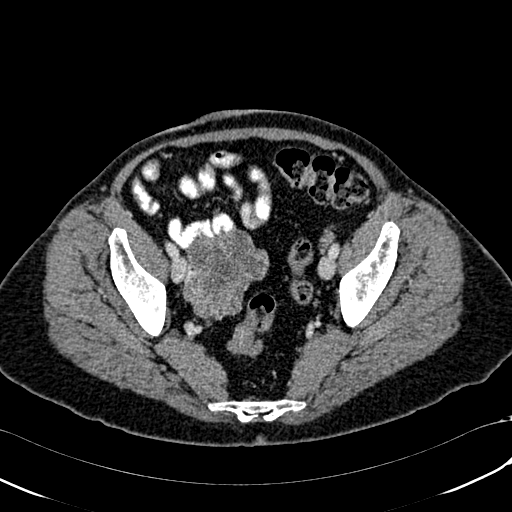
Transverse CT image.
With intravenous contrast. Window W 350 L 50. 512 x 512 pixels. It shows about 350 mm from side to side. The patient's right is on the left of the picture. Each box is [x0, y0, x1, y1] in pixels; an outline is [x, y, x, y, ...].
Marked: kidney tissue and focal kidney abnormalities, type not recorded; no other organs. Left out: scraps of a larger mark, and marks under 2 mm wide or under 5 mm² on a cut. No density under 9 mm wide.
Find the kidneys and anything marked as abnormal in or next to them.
This slice is roughly 11 cm below the level of the kidneys and shows no kidney.